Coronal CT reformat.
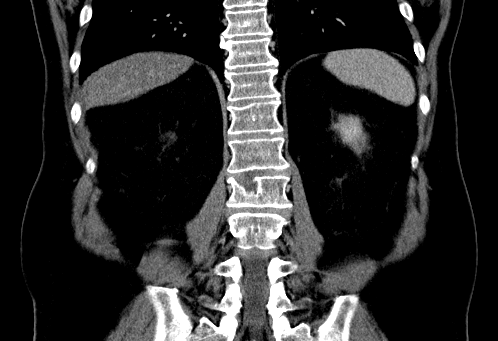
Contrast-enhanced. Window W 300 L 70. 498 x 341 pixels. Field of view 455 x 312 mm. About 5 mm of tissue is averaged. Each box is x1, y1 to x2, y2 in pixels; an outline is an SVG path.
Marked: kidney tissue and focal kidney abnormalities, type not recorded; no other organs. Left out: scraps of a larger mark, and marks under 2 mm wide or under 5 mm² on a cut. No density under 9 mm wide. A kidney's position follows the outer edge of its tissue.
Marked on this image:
The right kidney is not seen on this cut. Left kidney tissue: outline M343 115H350L351 116L355 115L360 121V123L362 125V128L364 130V140L359 146L349 147L343 141L338 129V121Z.
No focal lesion is recorded in the left kidney on this cut.